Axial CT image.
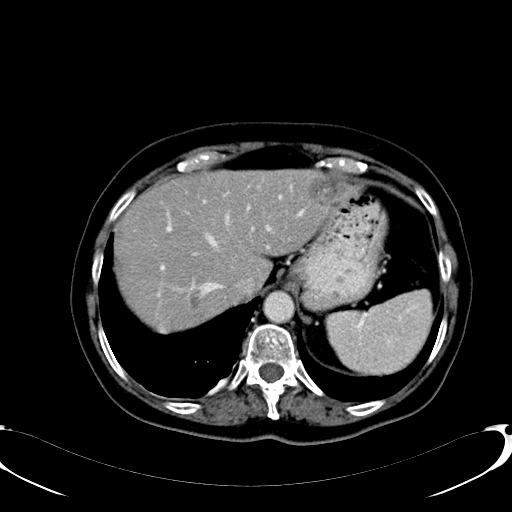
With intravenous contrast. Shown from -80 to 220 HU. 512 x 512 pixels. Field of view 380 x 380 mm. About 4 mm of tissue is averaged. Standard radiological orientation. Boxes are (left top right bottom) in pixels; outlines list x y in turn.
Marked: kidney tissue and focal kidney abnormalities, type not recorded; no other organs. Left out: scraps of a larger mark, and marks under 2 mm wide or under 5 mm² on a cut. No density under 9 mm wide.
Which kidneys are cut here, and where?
The slice lies above the level of the kidneys, by about 3 cm; no kidney tissue is cut.
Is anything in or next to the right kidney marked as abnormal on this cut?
No.
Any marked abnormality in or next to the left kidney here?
No.